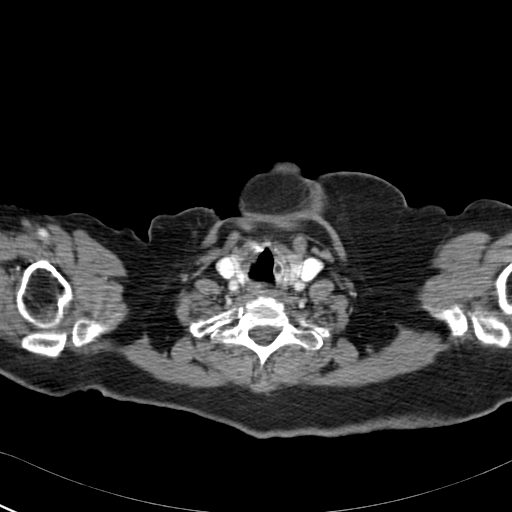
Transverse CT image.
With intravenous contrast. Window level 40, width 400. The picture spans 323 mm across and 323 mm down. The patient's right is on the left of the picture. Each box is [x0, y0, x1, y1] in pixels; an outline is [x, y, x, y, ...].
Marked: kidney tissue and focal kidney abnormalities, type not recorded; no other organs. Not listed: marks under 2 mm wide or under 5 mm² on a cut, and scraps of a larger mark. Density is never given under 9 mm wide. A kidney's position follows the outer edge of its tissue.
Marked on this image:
This slice is about 27 cm above the level of the kidneys and shows no kidney.